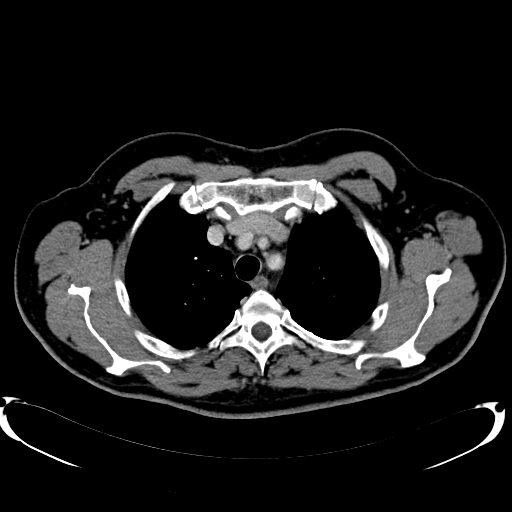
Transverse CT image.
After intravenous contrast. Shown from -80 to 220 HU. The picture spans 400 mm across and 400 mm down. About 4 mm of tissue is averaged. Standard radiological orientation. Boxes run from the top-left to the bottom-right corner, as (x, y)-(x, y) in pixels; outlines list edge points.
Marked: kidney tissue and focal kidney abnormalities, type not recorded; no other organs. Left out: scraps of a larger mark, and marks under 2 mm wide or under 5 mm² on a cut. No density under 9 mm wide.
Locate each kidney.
This slice is about 19 cm above the level of the kidneys and shows no kidney.
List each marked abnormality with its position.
None.